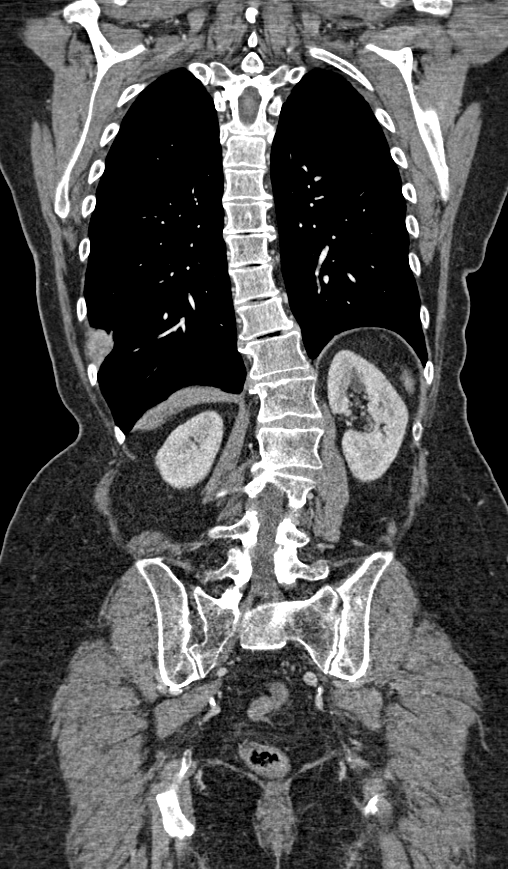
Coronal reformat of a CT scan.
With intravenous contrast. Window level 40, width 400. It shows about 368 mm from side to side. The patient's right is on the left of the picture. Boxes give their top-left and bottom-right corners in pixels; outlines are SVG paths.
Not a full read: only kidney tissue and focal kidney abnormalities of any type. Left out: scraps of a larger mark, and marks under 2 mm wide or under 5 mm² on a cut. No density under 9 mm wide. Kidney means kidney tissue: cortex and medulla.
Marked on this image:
Right kidney tissue: outline M205 411H216L222 419V442L216 454V461L206 476L191 488H174L163 480L162 476L158 471L154 458L171 432L197 414Z. Left kidney tissue: outline M341 351H352L378 369L387 378L400 395L408 412L409 422L407 424L404 438L396 457L388 469L376 481L370 483H363L353 475L342 454V439L343 435L347 430H354L360 433L366 434L375 431L377 429L375 427L374 420L370 414L373 409L370 405L368 396L365 394L366 389L363 383L361 381L356 380L349 385L346 390V394L349 404L345 410H333L329 405L327 387L328 370L335 355Z.
No lesion is recorded in either kidney on this cut.